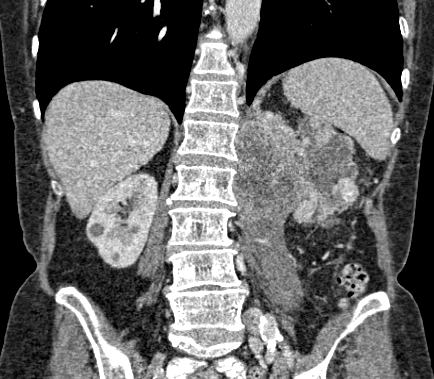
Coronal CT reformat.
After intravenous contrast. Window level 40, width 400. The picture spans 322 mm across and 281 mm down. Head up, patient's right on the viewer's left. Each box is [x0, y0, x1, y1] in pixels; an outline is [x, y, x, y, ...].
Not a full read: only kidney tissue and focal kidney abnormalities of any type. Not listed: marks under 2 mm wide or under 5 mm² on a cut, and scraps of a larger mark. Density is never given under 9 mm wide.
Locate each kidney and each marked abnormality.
Right kidney [84, 170, 159, 269]. The left kidney is absent.
| Finding | Site and notes | Size | Density | Location |
|---|---|---|---|---|
| lesion, right kidney | lateral mid portion | 11 x 10 mm | about 35 HU inside, hypodense to the adjacent parenchyma (150 HU) | [88, 222, 105, 237] |
| lesion, right kidney | only its edge is cut here | - | - | [112, 253, 120, 262] |
| lesion, right kidney | medial part | 8 x 6 mm | - | [127, 225, 139, 235] |